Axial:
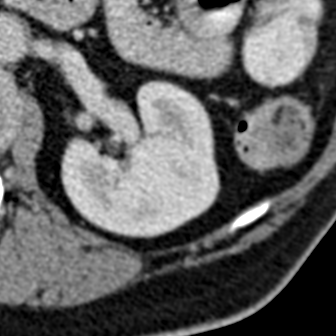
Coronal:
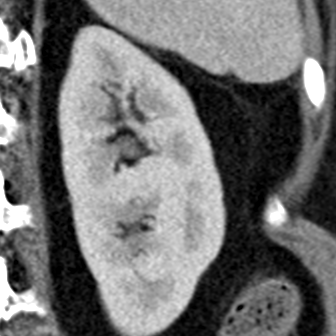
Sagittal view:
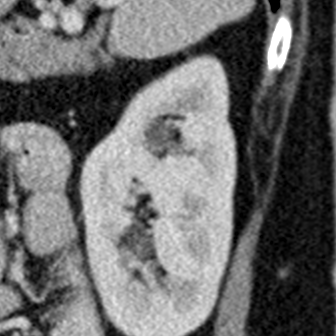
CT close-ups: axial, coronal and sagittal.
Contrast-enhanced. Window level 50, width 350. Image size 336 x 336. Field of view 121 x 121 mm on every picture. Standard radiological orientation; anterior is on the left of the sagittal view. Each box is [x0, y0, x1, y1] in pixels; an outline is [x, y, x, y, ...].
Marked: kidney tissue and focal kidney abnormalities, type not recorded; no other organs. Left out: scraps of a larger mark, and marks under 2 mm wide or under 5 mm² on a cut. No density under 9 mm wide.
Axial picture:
The left renal parenchyma is at [58, 78, 223, 241]; the slice crosses its interpolar region.
The left kidney shows no marked abnormality here.
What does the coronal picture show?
The left renal parenchyma is at [55, 23, 229, 335].
The left kidney shows no marked abnormality here.
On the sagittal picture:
The left renal parenchyma is at [78, 52, 241, 335].
No focal abnormality is marked in the left kidney on this image.